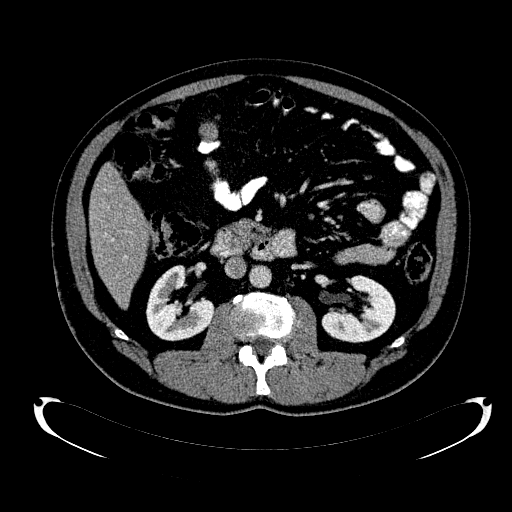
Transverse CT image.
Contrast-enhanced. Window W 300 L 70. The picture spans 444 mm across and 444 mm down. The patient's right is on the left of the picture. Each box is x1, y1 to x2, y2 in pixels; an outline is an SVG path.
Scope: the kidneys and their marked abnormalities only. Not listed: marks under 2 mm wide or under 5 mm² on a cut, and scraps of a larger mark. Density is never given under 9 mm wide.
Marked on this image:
Right kidney tissue: x1=145 y1=263 x2=216 y2=342; the slice crosses its mid portion. Left kidney x1=320 y1=274 x2=398 y2=345, cut through its mid portion.
No focal abnormality is marked in either kidney on this image.